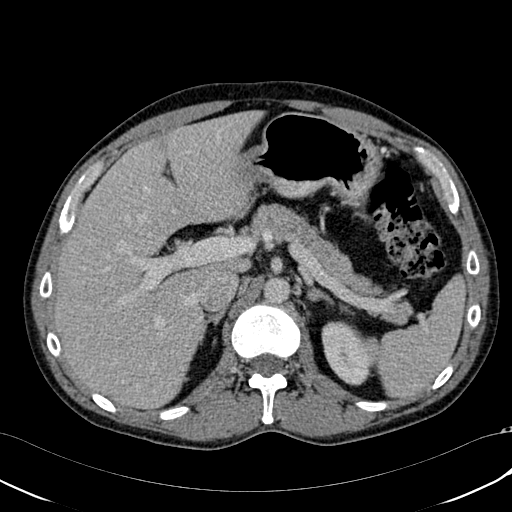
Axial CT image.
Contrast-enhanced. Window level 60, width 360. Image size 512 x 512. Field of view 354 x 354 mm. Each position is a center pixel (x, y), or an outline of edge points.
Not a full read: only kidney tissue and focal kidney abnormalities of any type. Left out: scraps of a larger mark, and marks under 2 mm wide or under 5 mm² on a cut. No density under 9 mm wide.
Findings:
No right kidney on this image. Left kidney tissue: outline (332, 324) (346, 325) (350, 327) (367, 350) (368, 374) (366, 378) (358, 385) (347, 382) (337, 375) (332, 369) (326, 356) (323, 331) (327, 326), cut through its upper pole.
No focal abnormality is marked in the left kidney on this image.